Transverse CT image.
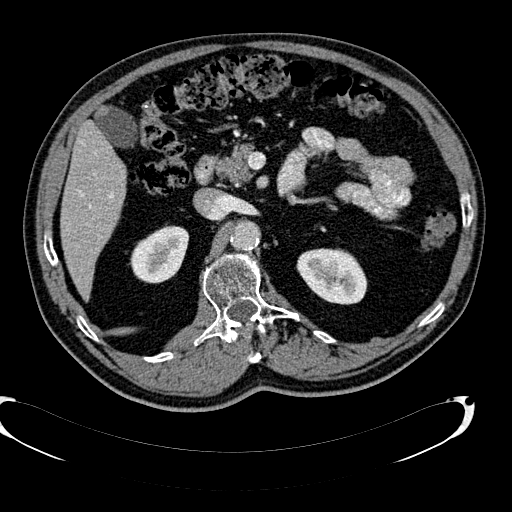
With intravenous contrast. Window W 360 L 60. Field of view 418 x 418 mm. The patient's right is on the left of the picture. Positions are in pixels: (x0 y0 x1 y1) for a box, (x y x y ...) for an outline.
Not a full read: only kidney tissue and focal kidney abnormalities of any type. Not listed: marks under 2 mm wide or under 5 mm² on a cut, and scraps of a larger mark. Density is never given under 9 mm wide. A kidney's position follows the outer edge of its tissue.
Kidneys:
Right kidney tissue: outline (169 227 178 227 184 229 189 234 189 244 187 245 184 260 181 263 178 272 174 276 163 280 160 283 150 283 138 278 136 276 134 268 132 267 132 255 134 254 137 245 142 240 146 239 149 235 157 232 160 229), at the level of its upper third. Left kidney tissue: outline (321 249 342 250 347 252 355 258 360 267 363 269 366 278 366 292 364 298 358 303 331 303 317 295 305 282 297 267 299 257 307 251), cut through its upper third.
No focal lesion is recorded in either kidney on this cut.